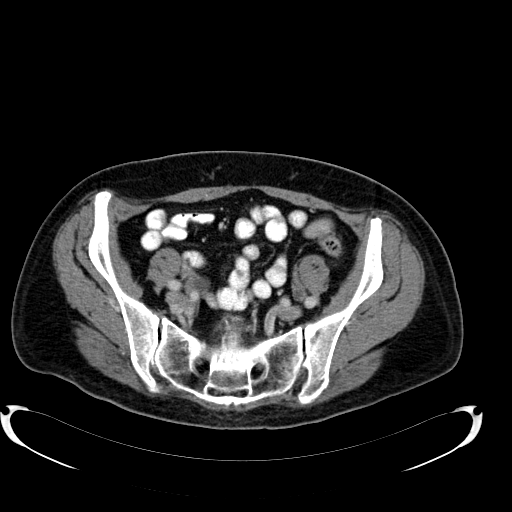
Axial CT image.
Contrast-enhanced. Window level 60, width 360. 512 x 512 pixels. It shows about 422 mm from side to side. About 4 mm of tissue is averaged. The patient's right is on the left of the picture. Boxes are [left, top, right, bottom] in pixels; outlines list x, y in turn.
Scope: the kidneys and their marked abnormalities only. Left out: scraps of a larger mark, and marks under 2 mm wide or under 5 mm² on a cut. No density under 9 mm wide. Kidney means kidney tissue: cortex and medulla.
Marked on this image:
No kidney is on this slice, which lies about 9 cm below the level of the kidneys.